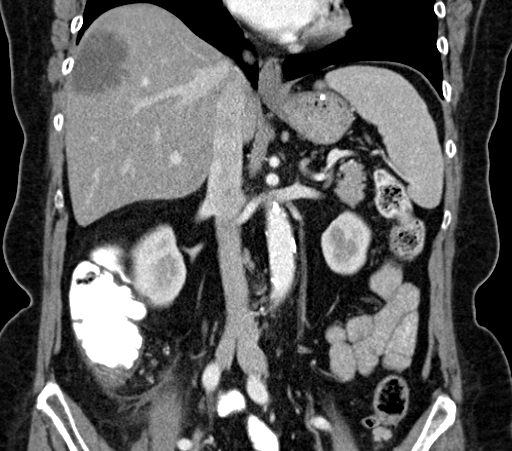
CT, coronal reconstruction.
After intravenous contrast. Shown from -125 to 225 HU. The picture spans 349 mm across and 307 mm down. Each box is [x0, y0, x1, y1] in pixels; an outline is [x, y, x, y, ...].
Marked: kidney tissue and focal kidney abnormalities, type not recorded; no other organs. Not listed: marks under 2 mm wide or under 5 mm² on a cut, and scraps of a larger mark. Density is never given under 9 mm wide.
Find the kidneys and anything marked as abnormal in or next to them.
Right kidney [132, 226, 188, 309]. Left kidney tissue: [319, 211, 373, 277].
No focal lesion is recorded in either kidney on this cut.